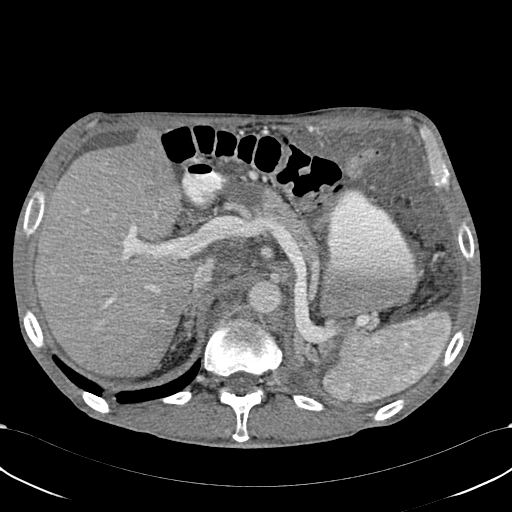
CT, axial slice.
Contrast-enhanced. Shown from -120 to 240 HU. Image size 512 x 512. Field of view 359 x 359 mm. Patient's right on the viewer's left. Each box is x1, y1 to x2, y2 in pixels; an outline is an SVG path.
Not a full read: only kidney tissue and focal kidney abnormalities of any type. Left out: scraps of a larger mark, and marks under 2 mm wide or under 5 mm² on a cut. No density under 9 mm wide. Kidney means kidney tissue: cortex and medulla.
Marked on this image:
The slice lies above the level of the kidney, by less than 3 cm; no kidney tissue is cut.